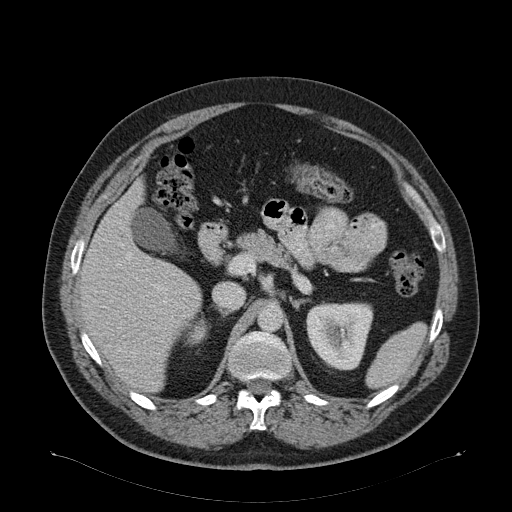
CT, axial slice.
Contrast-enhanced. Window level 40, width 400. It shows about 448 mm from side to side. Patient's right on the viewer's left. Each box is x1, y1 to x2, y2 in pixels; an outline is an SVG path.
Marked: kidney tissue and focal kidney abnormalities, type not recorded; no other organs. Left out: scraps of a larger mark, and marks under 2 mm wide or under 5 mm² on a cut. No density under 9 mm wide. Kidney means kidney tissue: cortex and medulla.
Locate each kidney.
The right renal parenchyma is at x1=187 y1=319 x2=209 y2=344, cut through its upper pole. Left kidney x1=305 y1=302 x2=375 y2=372, at the level of its upper pole.
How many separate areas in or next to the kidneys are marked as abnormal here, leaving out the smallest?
None.
No abnormality is recorded in either kidney on this cut.